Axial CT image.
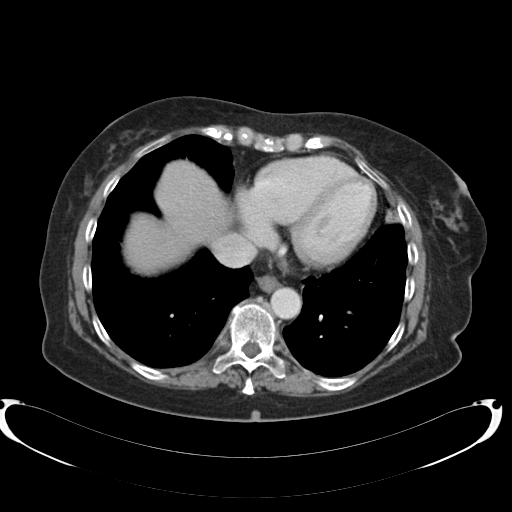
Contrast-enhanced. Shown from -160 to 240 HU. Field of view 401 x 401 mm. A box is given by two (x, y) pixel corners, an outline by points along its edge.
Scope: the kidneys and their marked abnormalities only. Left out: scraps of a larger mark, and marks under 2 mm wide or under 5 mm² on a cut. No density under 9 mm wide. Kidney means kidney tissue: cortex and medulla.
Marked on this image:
No kidney is on this slice, which lies roughly 6 cm above the level of the kidneys.